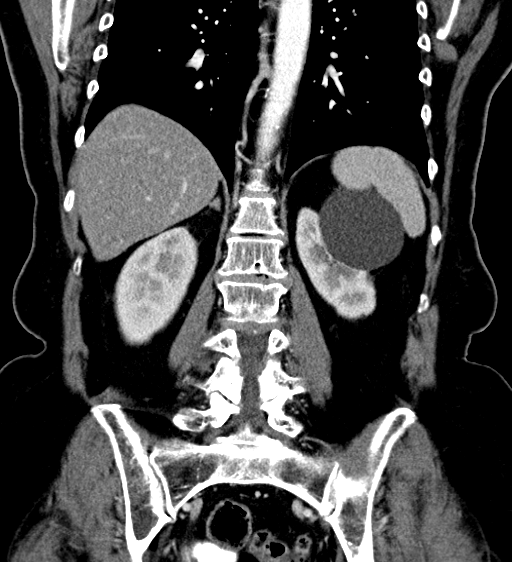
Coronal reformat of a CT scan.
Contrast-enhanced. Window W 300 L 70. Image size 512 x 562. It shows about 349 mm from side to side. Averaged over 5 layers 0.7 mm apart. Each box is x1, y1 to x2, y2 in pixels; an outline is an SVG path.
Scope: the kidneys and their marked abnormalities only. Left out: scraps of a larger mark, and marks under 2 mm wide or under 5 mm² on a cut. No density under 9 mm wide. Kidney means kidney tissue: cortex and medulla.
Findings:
The right renal parenchyma is at x1=114 y1=224 x2=198 y2=345. Left kidney tissue: outline M303 209H309L316 213L320 211L321 212L320 231L323 243L337 259L355 270L368 272L369 276L374 283L376 291V306L369 315L362 314L354 319L341 315L317 291L311 282L307 271L302 263L296 244V233L300 211Z.
- Focal lesion of the left kidney, 61 x 53 mm, outline M363 188H371L375 190L394 208L402 224L403 230V243L399 253L389 263L371 271L354 270L336 259L323 244L320 232L321 209L328 197L333 192L340 189L358 190Z; attenuation near 10 HU, close to water in density, darker than the nearby kidney tissue (about 90 HU).